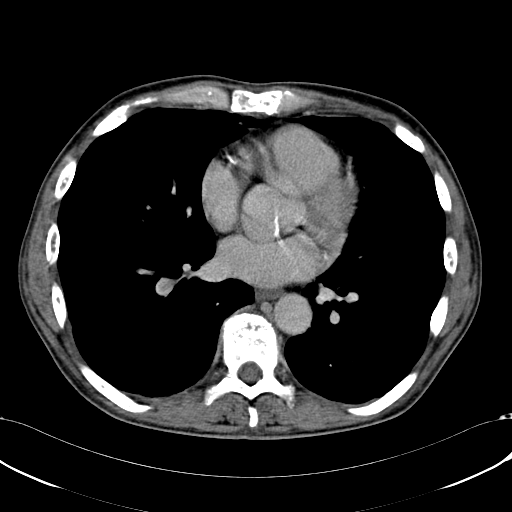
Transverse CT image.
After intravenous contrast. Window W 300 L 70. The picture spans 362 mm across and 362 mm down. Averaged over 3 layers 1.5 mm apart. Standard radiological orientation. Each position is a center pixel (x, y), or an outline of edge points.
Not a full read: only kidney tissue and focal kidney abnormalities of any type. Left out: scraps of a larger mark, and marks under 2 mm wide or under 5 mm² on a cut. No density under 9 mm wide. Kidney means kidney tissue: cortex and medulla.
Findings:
This slice is about 10 cm above the level of the kidneys and shows no kidney.